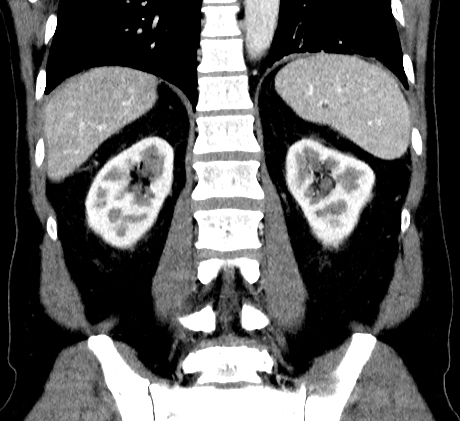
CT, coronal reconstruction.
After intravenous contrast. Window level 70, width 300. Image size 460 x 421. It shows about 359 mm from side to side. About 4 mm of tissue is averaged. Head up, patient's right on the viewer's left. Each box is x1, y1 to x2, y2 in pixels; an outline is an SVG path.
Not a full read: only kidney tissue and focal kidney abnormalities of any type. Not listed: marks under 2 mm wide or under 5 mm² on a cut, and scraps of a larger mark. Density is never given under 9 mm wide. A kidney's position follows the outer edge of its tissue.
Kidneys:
Right kidney tissue: outline M151 134H155L166 140L173 149V179L170 191L161 205L154 223L146 234L131 249L118 248L106 242L88 225L86 213V200L88 191L94 182L96 175L109 160L123 150L129 148L139 140Z. Left kidney tissue: outline M302 138L315 139L329 148L336 149L344 154L351 155L363 161L369 166L375 176L370 200L361 211L355 228L351 234L338 246H327L323 244L315 236L301 207L288 189L286 180V161L288 149L294 143Z.
No lesion is recorded in either kidney on this cut.